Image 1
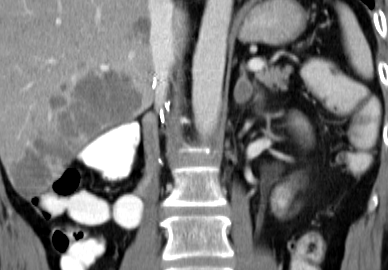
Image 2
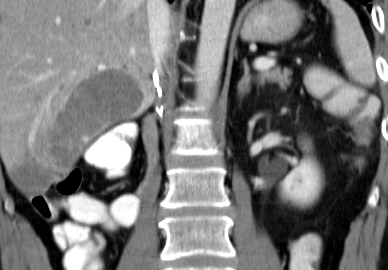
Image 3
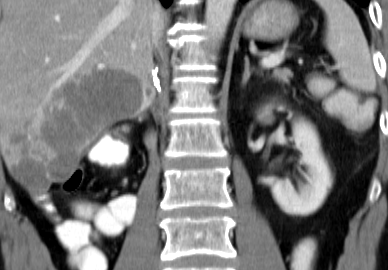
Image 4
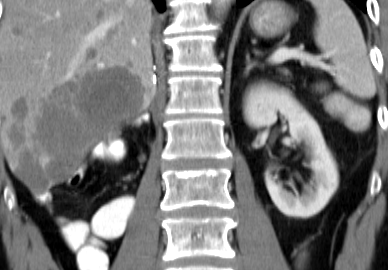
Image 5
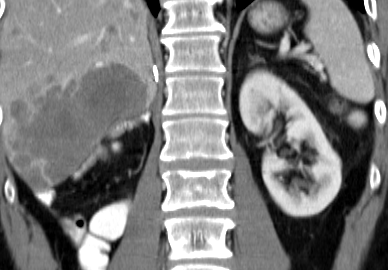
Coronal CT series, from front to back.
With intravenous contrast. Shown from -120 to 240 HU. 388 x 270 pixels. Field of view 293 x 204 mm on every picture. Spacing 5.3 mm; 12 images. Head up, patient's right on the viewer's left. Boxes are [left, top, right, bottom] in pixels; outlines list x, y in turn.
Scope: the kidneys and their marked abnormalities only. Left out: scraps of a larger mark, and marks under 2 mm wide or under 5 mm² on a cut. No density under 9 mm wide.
Left kidney: first seen on image 2. The left kidney shows a focal abnormality that goes on past image 5.
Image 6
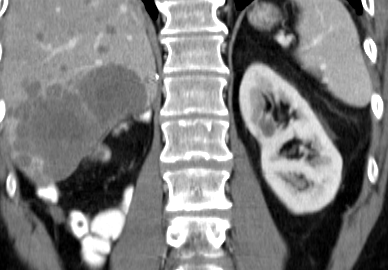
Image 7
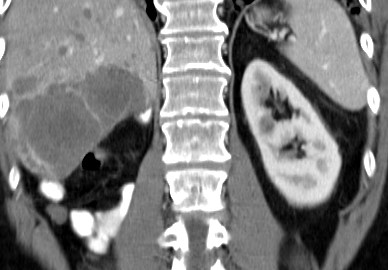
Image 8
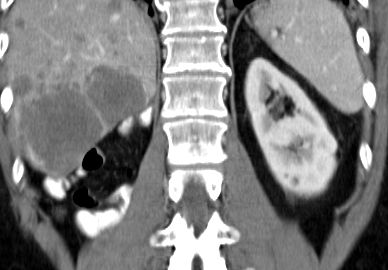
Image 8: left kidney [244, 56, 340, 197]. The left kidney has a focal abnormality of 1.6 x 1.1 cm, medial interpolar region, on images 5 to 7, widest on image 6 at [257, 118, 276, 138]; average density 35 HU, darker than the nearby kidney tissue (about 140 HU). A further focal abnormality on the left goes on past image 8.
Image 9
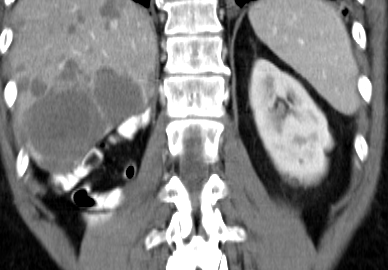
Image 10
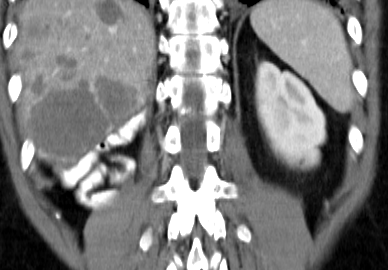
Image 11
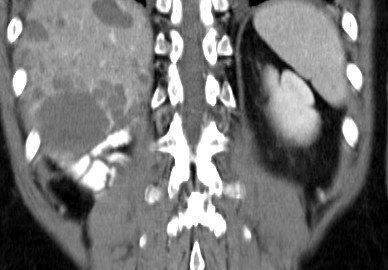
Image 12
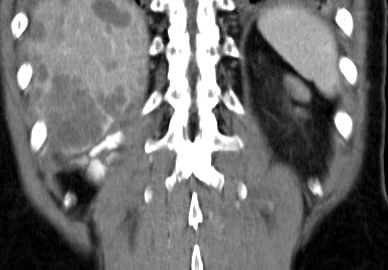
On image 10, left kidney [255, 59, 328, 167]. 0.7 x 0.6 cm focal abnormality of the left kidney, posteromedial lower pole, on images 8 to 9, widest on image 9 at [289, 178, 300, 188]. 0.5 x 0.3 cm focal abnormality of the left kidney, posterior part, at the junction of the lower pole and interpolar region, on image 9 at [299, 158, 304, 165]. The left kidney ends on image 12.
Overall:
The right kidney is absent.
Left kidney: about 13 cm long, about 170 mL of kidney tissue, three marked focal abnormalities seen on these images.